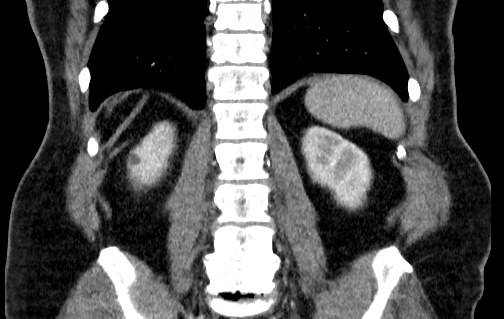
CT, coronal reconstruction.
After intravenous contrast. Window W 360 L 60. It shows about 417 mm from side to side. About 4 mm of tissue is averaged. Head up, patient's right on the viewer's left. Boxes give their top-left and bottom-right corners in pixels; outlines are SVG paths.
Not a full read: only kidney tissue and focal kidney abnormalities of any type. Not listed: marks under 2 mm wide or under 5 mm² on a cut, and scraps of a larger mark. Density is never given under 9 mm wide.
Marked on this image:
Right kidney tissue: outline M161 122H168L173 127L175 132L174 145L171 150L165 175L160 181L154 184L136 187L132 184L131 181L129 164H138L140 162V159L132 153L154 127Z. Left kidney x1=301 y1=124 x2=375 y2=212.
- Abnormality of the right kidney, lateral part, 10 x 9 mm, at x1=128 y1=153 x2=142 y2=166.